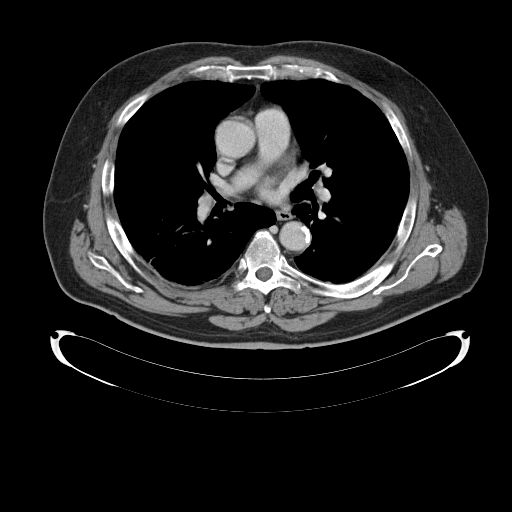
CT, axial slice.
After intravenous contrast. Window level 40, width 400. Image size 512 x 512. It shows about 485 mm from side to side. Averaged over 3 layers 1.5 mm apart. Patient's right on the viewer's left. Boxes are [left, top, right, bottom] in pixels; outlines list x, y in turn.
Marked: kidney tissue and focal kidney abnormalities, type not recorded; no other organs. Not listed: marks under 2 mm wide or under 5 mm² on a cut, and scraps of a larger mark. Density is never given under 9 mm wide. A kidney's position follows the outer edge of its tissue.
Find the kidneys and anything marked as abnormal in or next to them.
The slice lies above the level of the kidneys, by roughly 14 cm; no kidney tissue is cut.